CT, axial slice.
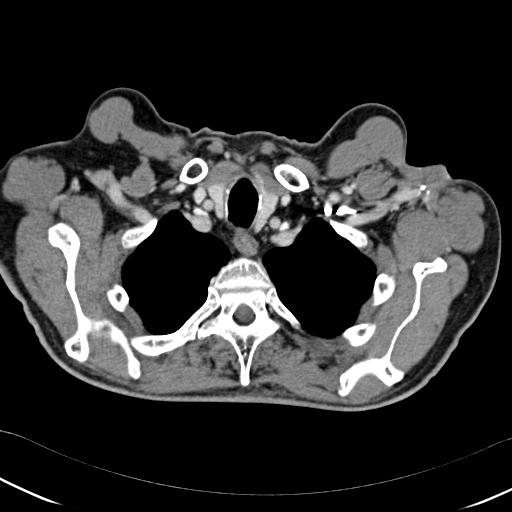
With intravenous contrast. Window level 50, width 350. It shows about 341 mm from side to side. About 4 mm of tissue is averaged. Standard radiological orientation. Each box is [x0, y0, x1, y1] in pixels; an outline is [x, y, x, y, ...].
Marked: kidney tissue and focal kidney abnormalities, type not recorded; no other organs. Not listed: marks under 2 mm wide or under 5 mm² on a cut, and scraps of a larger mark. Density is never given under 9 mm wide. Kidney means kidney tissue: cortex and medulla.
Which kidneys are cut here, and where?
This slice is roughly 23 cm above the level of the kidneys and shows no kidney.
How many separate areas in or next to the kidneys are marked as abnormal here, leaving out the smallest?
None.